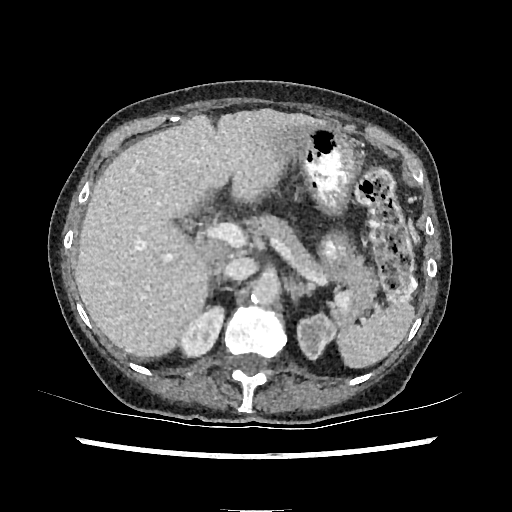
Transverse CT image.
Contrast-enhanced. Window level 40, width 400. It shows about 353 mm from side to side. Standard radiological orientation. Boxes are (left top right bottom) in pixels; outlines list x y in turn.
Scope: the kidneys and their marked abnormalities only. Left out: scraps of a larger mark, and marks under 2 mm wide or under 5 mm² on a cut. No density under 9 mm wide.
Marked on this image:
The right renal parenchyma is at (181 304 226 358); the slice crosses its upper third. Left kidney (296 312 337 362), cut through its upper third.
No focal lesion is recorded in either kidney on this cut.